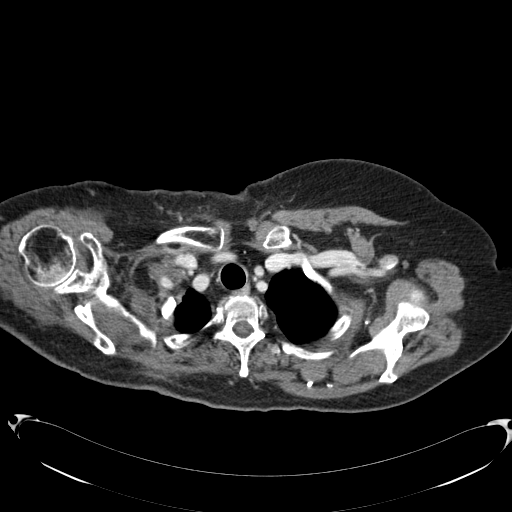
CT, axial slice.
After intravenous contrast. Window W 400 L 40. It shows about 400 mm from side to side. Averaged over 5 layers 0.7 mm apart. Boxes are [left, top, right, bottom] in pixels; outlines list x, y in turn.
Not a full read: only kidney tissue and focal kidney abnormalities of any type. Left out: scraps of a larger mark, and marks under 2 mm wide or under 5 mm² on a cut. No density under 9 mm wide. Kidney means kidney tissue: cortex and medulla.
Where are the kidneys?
This slice is roughly 24 cm above the level of the kidneys and shows no kidney.
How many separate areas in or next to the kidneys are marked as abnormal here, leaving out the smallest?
None.